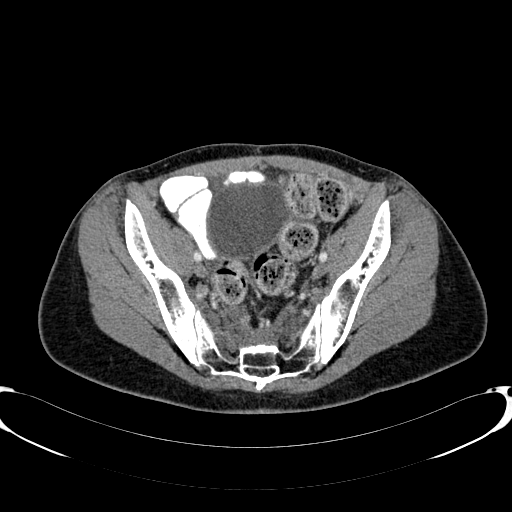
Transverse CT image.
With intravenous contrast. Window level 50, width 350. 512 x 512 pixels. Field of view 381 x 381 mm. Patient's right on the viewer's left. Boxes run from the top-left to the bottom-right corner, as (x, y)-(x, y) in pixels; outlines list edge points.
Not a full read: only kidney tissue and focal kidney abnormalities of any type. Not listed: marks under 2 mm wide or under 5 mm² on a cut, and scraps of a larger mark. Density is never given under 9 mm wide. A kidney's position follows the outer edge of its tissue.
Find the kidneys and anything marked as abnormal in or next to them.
No kidney is on this slice, which lies roughly 9 cm below the level of the kidneys.